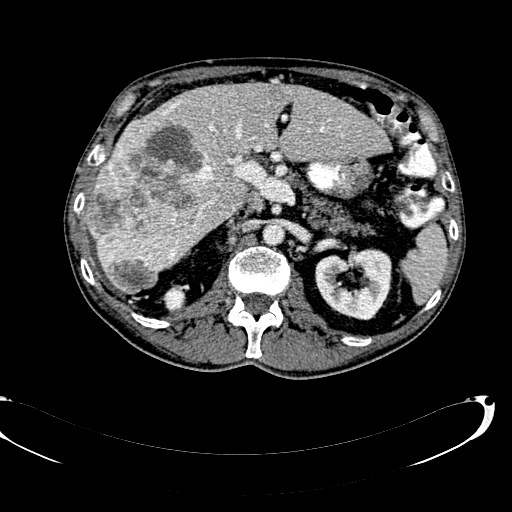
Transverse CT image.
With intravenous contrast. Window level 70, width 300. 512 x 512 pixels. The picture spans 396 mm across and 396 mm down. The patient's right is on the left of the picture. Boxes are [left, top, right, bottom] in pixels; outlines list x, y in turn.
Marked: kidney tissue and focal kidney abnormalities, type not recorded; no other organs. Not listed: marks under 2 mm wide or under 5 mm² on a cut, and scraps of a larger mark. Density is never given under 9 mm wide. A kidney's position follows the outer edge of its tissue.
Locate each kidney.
The right kidney is absent. Left kidney tissue: [313, 248, 394, 321].
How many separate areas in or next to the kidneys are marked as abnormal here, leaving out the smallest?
None.
No lesion is recorded in the left kidney on this cut.